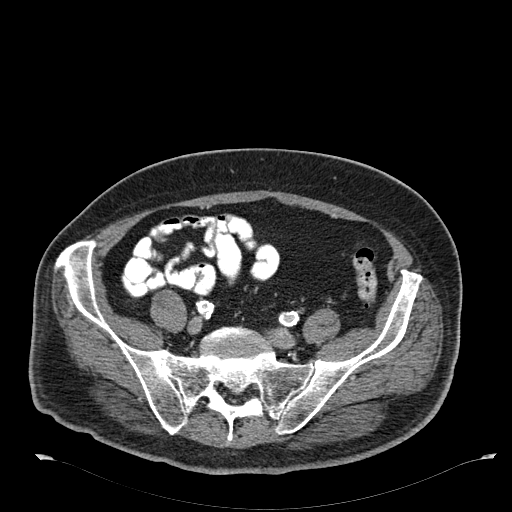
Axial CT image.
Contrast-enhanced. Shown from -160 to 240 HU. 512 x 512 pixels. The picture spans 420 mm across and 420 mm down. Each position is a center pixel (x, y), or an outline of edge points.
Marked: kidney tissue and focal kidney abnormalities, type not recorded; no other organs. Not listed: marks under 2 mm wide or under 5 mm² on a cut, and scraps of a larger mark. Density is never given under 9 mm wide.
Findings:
The slice lies below the level of the kidneys, by roughly 10 cm; no kidney tissue is cut.